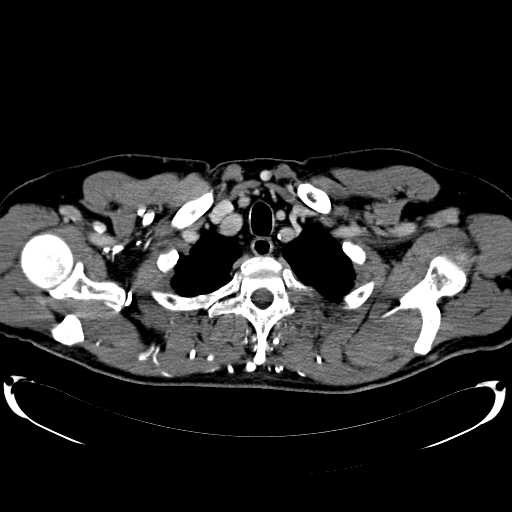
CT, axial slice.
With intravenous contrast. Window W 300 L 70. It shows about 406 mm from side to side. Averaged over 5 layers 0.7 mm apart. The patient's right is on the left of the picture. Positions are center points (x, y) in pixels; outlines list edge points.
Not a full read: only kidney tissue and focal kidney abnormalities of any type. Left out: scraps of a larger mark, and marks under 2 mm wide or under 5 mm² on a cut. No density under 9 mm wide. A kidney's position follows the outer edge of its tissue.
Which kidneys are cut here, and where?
No kidney is on this slice, which lies about 28 cm above the level of the kidneys.
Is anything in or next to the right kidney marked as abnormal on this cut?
No.
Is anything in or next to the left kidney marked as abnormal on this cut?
No.